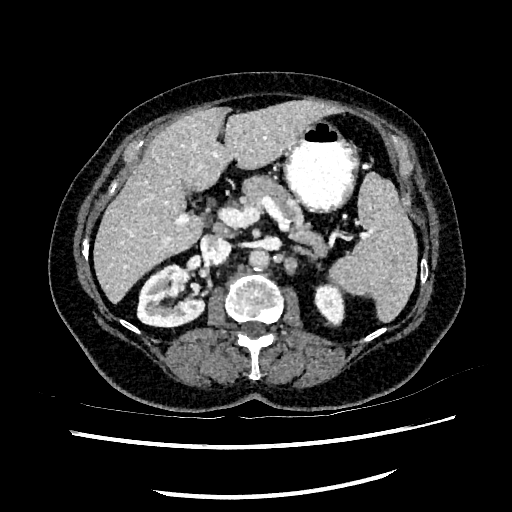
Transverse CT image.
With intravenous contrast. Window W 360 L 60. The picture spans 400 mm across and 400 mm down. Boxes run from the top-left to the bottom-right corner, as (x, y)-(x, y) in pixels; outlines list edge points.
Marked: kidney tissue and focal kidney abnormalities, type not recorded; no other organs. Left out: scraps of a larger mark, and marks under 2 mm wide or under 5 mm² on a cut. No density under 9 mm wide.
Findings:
Right kidney tissue: outline (168, 266) (180, 267) (181, 280) (181, 268) (185, 273) (185, 281) (183, 285) (182, 284) (180, 286) (179, 291) (176, 293) (167, 293) (162, 300) (161, 304) (163, 306) (173, 307) (183, 301) (200, 300) (204, 303) (205, 310) (197, 319) (177, 327) (164, 328) (143, 323) (137, 316) (137, 307) (139, 305) (140, 292) (143, 286) (150, 278) (163, 268), cut through its interpolar region. Left kidney tissue: outline (320, 286) (335, 286) (340, 292) (344, 301) (344, 310) (342, 315) (342, 319) (340, 322) (334, 323) (329, 321) (320, 312) (316, 304) (316, 292), at the level of its upper pole.
The left kidney shows no marked lesion here.